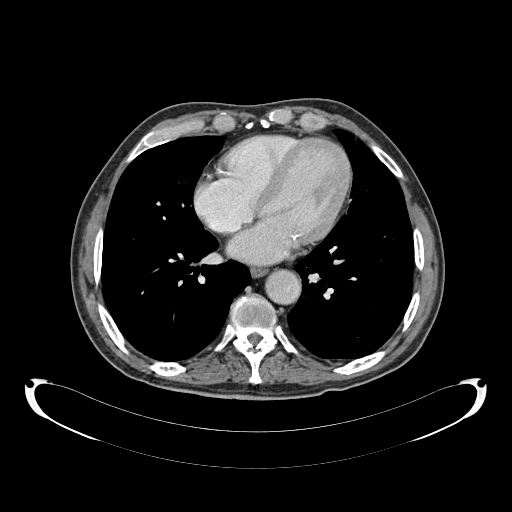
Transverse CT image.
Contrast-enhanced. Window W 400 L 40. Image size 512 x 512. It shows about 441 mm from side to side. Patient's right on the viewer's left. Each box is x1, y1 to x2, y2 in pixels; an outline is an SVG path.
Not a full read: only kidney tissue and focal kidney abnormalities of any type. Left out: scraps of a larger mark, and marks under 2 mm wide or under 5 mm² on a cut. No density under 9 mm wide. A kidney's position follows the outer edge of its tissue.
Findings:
This slice is about 9 cm above the level of the kidneys and shows no kidney.